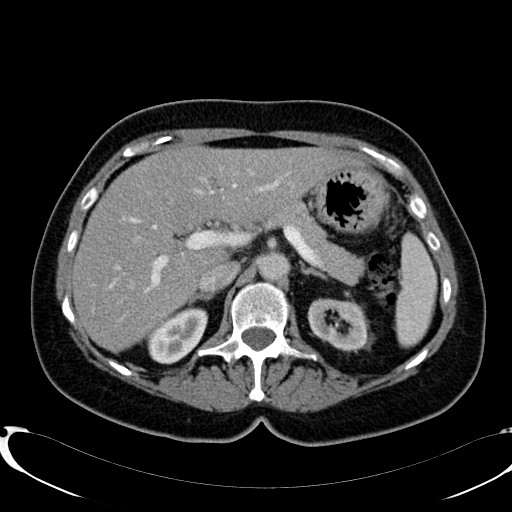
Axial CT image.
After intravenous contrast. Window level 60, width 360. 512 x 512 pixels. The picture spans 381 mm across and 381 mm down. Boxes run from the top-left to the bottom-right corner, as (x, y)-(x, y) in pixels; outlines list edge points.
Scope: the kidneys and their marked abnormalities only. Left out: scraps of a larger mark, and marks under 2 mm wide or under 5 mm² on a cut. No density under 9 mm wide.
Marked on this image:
The right renal parenchyma is at (147, 307)-(209, 366), at the level of its upper third. Left kidney tissue: (306, 296)-(370, 354).
No abnormality is recorded in either kidney on this cut.